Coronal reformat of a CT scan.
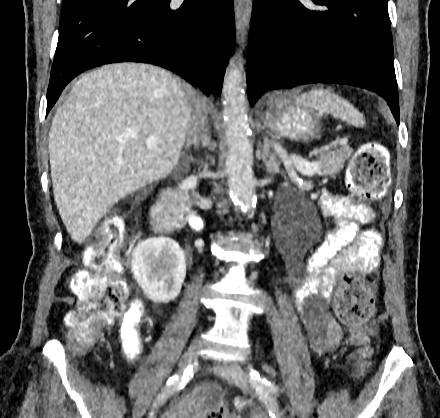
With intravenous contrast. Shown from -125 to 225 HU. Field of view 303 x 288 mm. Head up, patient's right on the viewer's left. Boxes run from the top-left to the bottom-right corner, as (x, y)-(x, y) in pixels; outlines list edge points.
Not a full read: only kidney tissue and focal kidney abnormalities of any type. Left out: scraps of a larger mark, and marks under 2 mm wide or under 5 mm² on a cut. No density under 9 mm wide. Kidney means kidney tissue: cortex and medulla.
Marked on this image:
The right renal parenchyma is at (131, 235)-(188, 304). No left kidney on this image.
The right kidney shows no marked focal lesion here.